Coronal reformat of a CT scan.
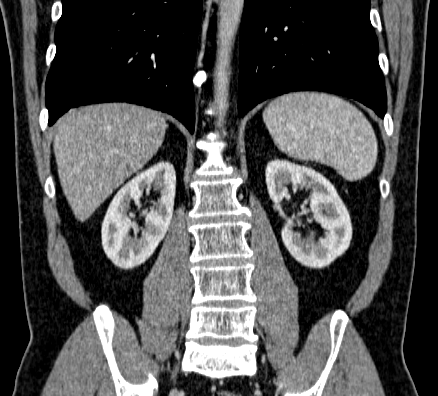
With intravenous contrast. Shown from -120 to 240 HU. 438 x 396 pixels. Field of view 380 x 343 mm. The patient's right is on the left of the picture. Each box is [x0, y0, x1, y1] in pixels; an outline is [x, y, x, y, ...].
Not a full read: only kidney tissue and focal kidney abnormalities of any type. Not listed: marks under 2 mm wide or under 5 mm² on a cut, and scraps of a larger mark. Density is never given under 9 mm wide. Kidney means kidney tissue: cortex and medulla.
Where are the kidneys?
The right renal parenchyma is at [99, 159, 178, 272]. Left kidney [264, 157, 354, 272].
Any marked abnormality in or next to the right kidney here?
No. No abnormality is recorded in the right kidney on this cut.
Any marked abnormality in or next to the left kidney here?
No. No focal abnormality is marked in the left kidney on this image.